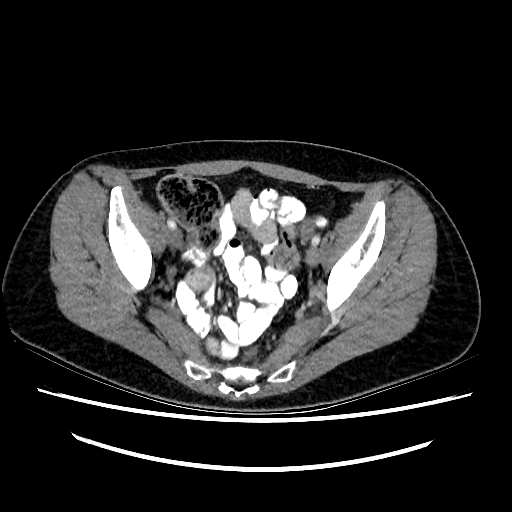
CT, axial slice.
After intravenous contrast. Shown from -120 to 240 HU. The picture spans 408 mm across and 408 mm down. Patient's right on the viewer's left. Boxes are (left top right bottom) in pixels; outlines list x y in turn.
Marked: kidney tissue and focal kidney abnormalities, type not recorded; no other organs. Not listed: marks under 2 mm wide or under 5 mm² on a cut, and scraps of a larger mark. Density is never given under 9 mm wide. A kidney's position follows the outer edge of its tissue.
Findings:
This slice is about 14 cm below the level of the kidneys and shows no kidney.